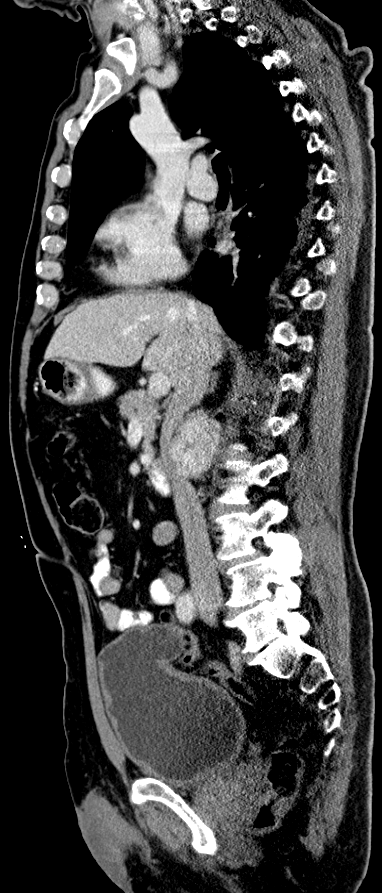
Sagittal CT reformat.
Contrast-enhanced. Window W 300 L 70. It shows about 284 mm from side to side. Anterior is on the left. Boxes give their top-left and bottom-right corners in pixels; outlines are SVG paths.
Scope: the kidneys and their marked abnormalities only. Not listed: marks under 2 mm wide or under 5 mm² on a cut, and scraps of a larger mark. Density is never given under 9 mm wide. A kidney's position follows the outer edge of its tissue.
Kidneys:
The right renal parenchyma is at x1=169 y1=409 x2=222 y2=481, as outlined; it is close to the midline and possibly not kidney.
No focal abnormality is recorded in the right kidney on this cut.